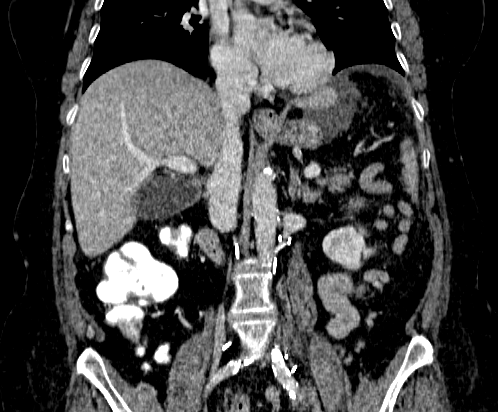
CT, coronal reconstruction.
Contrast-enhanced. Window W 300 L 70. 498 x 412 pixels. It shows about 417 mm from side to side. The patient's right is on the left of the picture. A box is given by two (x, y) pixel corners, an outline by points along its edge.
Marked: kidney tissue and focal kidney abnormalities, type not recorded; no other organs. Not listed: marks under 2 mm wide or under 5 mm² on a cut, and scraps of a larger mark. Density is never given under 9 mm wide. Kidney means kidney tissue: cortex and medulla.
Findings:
The right kidney is not seen on this cut. Left kidney (321, 225)-(372, 272).
No focal abnormality is marked in the left kidney on this image.